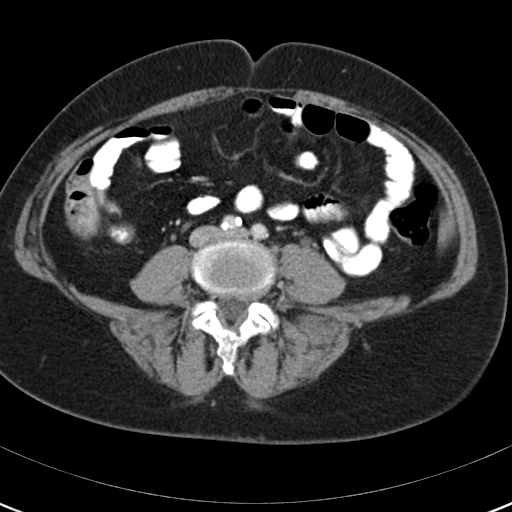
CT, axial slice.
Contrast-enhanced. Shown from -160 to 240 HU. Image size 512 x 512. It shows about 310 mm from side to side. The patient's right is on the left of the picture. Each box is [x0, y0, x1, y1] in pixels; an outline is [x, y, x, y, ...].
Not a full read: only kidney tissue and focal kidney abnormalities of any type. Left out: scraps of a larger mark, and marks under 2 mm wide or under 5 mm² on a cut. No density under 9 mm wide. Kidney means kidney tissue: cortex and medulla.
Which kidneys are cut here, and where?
This slice is about 5 cm below the level of the kidneys and shows no kidney.
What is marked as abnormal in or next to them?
None.